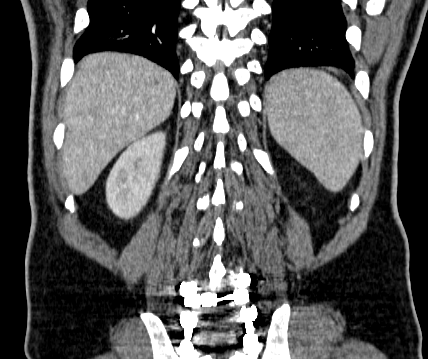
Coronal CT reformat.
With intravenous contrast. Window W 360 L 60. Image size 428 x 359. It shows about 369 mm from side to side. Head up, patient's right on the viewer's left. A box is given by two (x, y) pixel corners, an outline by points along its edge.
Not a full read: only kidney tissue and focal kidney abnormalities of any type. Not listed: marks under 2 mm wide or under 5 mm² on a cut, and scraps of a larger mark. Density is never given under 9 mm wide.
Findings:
The right renal parenchyma is at (104, 130)-(168, 221). The left kidney is not seen on this cut.
No focal abnormality is recorded in the right kidney on this cut.